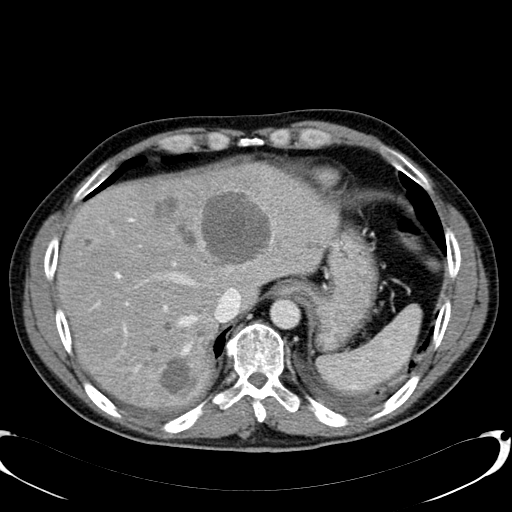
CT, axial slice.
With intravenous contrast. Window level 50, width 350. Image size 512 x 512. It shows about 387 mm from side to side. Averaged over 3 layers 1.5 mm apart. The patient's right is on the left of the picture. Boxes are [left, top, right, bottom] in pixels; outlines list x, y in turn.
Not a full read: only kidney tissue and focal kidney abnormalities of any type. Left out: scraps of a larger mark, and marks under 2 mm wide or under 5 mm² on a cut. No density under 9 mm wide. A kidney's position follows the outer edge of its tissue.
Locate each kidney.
The slice lies above the level of the kidney, by roughly 3 cm; no kidney tissue is cut.
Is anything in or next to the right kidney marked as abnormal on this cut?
No.
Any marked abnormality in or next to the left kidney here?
No.